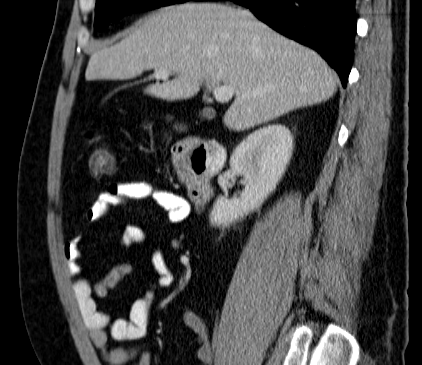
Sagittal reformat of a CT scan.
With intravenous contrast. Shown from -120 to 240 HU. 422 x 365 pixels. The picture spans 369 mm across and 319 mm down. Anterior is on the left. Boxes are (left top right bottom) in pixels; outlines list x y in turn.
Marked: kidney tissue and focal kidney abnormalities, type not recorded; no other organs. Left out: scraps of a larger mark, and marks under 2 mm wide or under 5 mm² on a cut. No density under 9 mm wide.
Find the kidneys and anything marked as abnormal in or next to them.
Right kidney tissue: outline (271 123 283 124 292 136 292 154 286 164 283 174 276 186 259 206 234 225 223 229 218 226 215 226 212 221 211 214 217 200 222 197 224 199 231 199 238 197 245 186 242 182 243 176 237 172 232 171 230 158 233 152 238 145 248 136 256 130 259 130 262 127 266 127).
No focal lesion is recorded in the right kidney on this cut.